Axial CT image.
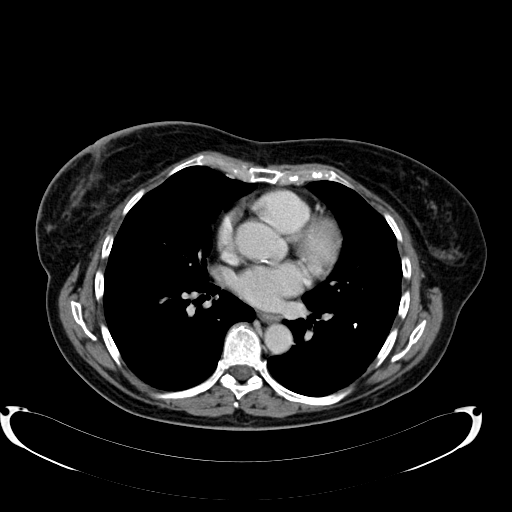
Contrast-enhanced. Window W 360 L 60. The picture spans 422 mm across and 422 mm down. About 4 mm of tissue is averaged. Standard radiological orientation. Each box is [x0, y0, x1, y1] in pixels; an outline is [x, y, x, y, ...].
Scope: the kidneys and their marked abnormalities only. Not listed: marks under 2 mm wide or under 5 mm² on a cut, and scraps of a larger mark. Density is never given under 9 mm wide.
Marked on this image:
No kidney is on this slice, which lies about 10 cm above the level of the kidneys.